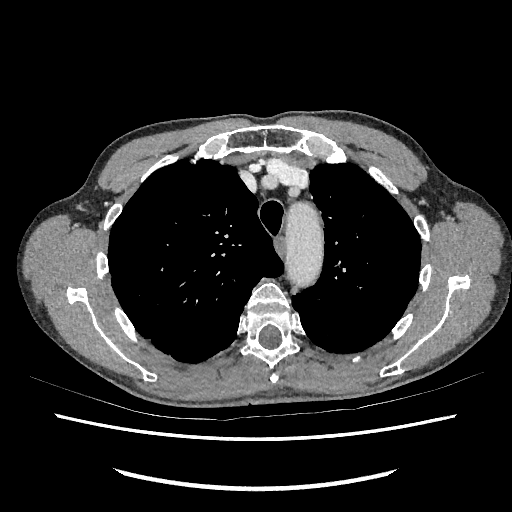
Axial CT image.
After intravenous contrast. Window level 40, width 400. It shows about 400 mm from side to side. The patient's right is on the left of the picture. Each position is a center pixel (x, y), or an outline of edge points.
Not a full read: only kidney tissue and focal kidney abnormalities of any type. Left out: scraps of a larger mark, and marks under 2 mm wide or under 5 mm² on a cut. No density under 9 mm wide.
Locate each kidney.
No kidney is on this slice, which lies roughly 21 cm above the level of the kidneys.
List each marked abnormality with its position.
None.